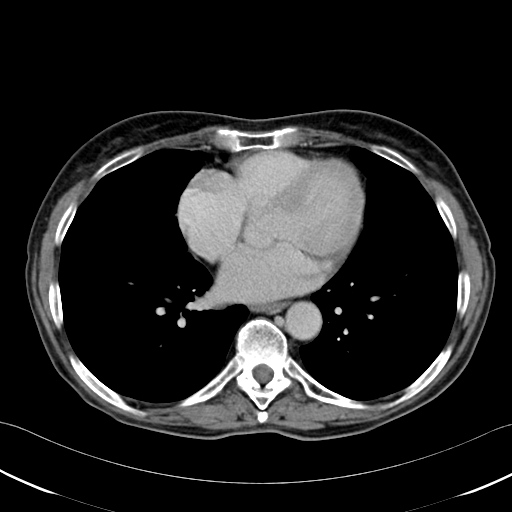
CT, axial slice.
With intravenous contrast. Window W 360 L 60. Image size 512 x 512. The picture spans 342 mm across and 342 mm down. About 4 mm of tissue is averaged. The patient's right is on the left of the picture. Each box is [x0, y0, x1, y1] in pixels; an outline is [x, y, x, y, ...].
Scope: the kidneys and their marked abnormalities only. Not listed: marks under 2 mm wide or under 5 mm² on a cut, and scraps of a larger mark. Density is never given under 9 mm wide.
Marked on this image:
The slice lies above the level of the kidneys, by roughly 10 cm; no kidney tissue is cut.